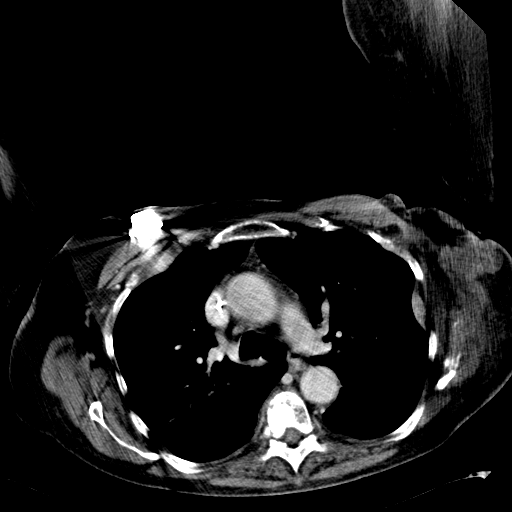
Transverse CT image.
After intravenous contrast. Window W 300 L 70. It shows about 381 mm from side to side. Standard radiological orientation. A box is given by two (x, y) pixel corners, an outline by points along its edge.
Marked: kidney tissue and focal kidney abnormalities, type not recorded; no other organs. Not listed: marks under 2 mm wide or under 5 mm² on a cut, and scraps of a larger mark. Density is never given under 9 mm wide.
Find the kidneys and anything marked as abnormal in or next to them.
No kidney is on this slice, which lies roughly 13 cm above the level of the kidneys.